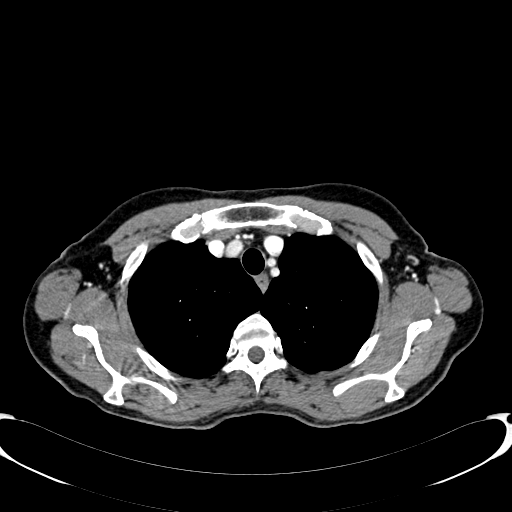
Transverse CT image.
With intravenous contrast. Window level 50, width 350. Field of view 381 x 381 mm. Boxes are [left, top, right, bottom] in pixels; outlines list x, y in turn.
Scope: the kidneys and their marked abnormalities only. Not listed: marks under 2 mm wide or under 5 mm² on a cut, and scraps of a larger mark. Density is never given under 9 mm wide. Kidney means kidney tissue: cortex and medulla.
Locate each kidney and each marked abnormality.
The slice lies above the level of the kidneys, by roughly 24 cm; no kidney tissue is cut.